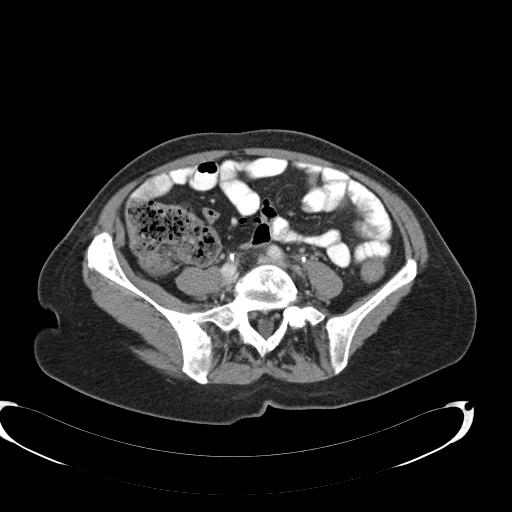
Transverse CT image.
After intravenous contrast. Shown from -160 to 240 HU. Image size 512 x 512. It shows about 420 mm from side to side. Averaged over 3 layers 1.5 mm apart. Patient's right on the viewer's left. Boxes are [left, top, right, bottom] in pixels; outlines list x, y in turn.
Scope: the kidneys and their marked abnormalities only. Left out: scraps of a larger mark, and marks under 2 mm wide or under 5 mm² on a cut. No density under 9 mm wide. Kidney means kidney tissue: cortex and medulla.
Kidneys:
The slice lies below the level of the kidneys, by about 6 cm; no kidney tissue is cut.